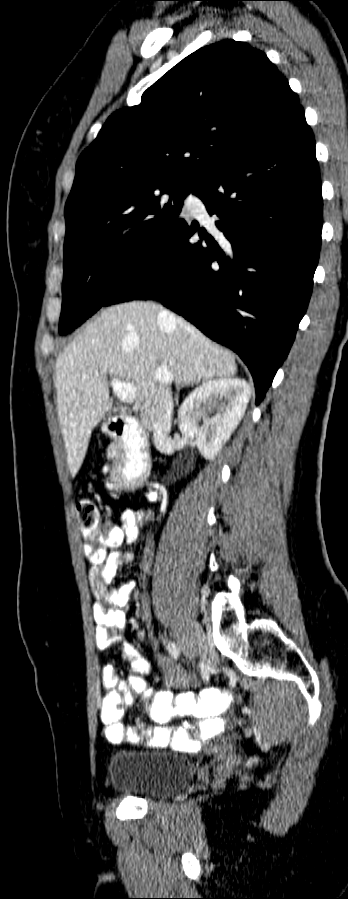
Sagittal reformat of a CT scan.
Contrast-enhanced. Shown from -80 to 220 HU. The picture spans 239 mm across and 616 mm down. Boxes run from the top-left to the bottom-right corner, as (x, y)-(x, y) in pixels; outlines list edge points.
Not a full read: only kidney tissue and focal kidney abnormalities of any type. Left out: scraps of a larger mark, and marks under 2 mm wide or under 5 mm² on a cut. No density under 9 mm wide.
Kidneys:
Right kidney tissue: (176, 377)-(253, 459).
The right kidney shows no marked focal lesion here.